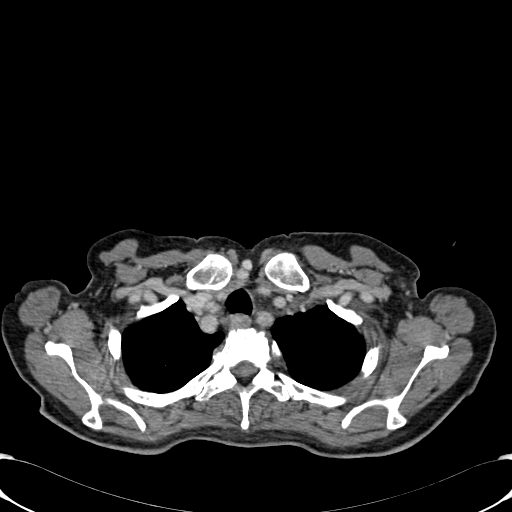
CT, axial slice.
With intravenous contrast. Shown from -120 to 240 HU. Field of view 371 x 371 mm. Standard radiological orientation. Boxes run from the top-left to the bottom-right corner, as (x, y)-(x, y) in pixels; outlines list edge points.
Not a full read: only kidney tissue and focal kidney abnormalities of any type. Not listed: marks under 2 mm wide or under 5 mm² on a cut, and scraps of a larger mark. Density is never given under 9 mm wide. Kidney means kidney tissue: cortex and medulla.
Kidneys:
The slice lies above the level of the kidneys, by about 27 cm; no kidney tissue is cut.